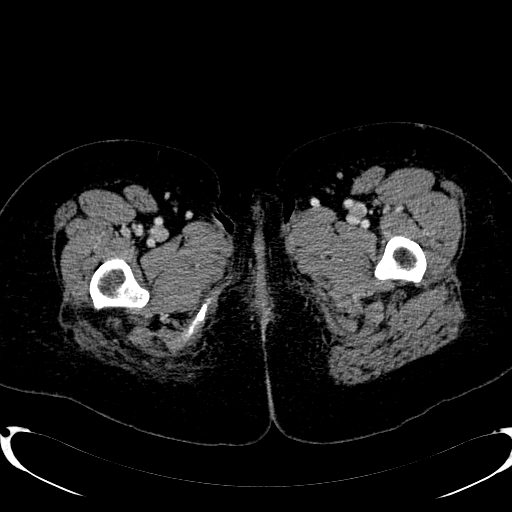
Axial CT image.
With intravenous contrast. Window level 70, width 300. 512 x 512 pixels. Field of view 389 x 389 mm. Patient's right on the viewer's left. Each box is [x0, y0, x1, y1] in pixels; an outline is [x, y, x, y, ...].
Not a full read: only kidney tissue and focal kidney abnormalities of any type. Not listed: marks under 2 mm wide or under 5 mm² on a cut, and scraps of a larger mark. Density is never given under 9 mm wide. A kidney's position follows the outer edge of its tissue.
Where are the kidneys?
This slice is roughly 24 cm below the level of the kidneys and shows no kidney.
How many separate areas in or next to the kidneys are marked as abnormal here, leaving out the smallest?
None.